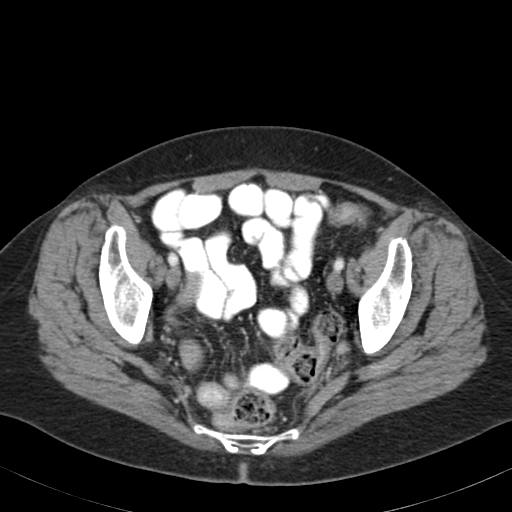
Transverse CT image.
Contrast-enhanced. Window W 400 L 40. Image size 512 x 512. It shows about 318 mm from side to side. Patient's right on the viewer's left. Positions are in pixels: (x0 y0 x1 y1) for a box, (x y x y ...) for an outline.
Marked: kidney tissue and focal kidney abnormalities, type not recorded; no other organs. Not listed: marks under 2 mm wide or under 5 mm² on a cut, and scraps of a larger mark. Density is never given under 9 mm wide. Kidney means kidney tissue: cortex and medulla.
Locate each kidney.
This slice is roughly 15 cm below the level of the kidneys and shows no kidney.
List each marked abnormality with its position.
None.